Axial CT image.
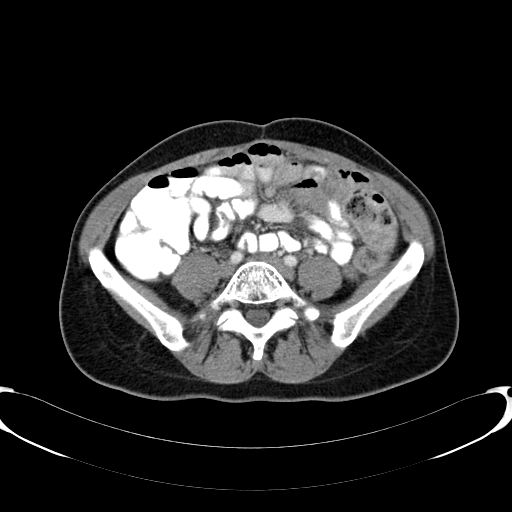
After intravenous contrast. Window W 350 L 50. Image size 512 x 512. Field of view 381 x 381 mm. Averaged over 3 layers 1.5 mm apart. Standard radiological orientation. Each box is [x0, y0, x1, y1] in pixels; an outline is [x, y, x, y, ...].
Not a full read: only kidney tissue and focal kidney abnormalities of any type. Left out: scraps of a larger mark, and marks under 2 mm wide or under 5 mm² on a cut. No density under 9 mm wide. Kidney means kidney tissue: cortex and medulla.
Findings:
The slice lies below the level of the kidneys, by about 3 cm; no kidney tissue is cut.